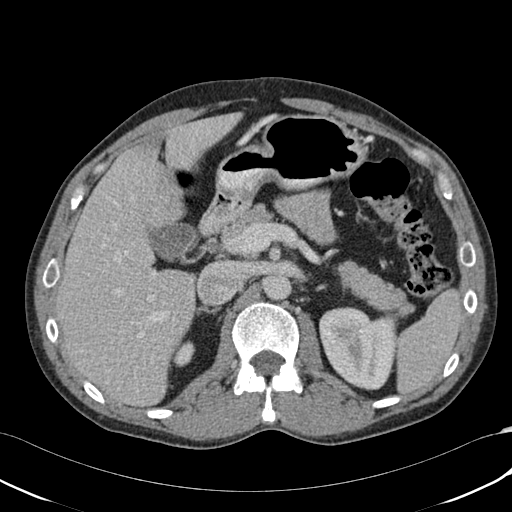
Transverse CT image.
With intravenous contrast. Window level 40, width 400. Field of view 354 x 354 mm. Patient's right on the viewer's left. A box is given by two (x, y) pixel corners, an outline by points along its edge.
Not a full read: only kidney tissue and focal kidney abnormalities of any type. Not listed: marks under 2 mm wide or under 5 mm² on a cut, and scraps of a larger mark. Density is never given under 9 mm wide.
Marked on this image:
Right kidney tissue: outline (187, 344) (191, 344) (193, 346) (193, 355) (191, 357) (190, 361) (184, 365) (178, 364) (176, 362) (176, 356) (178, 351) (181, 347); the slice crosses its upper third. Left kidney tissue: outline (347, 307) (351, 307) (351, 309) (362, 312) (368, 318) (368, 321) (372, 323) (379, 321) (384, 318) (394, 319) (395, 325) (393, 331) (395, 341) (393, 360) (385, 382) (377, 390) (355, 387) (353, 383) (344, 378) (334, 368) (323, 347) (320, 333) (320, 322) (323, 316) (330, 310) (341, 310), at the level of its upper third.
No abnormality is recorded in either kidney on this cut.